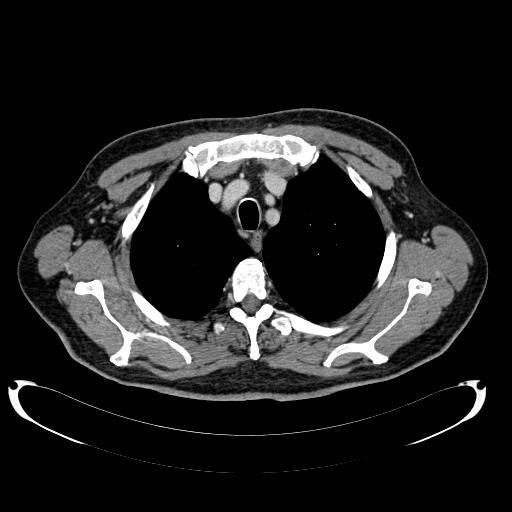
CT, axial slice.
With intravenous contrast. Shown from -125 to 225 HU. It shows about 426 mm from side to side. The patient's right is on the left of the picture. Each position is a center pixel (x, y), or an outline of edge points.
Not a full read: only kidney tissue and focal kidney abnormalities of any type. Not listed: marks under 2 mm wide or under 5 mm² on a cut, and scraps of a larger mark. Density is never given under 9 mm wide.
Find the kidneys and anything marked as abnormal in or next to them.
The slice lies above the level of the kidneys, by roughly 23 cm; no kidney tissue is cut.